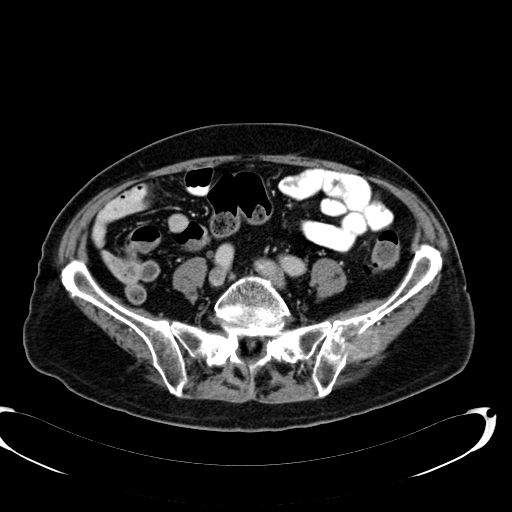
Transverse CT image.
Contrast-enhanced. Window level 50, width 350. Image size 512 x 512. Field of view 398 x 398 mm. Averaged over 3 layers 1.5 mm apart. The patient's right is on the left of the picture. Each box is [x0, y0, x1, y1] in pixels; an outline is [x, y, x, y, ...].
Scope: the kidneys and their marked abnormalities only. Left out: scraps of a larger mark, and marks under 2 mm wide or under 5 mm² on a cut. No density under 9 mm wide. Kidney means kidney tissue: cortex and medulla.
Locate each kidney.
The slice lies below the level of the kidneys, by about 7 cm; no kidney tissue is cut.
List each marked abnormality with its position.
None.